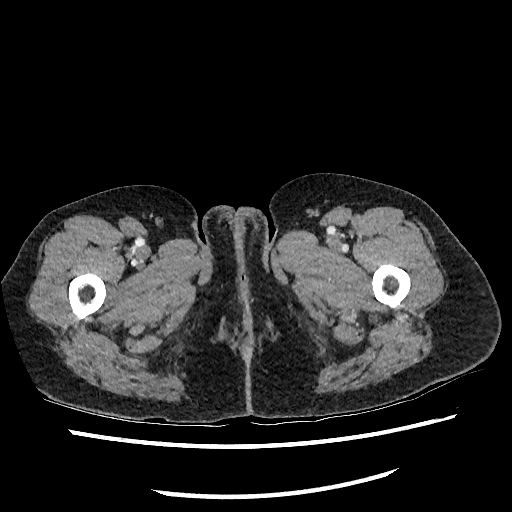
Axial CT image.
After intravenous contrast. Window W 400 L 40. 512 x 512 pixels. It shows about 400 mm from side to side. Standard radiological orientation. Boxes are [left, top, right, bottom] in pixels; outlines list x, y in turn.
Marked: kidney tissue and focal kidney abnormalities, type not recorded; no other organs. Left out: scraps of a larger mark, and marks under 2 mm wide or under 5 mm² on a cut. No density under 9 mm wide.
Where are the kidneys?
No kidney is on this slice, which lies about 22 cm below the level of the kidneys.
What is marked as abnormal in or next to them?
None.